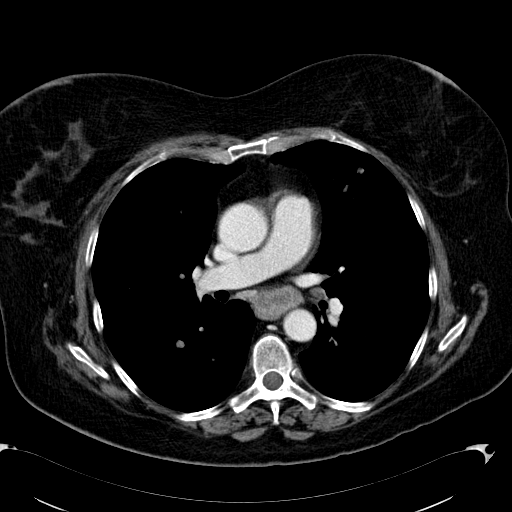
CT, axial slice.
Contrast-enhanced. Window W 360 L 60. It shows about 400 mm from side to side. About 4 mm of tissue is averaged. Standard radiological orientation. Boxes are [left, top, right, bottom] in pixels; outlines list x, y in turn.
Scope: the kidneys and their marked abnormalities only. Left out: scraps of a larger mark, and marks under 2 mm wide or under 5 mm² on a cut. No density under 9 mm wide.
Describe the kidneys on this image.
This slice is about 12 cm above the level of the kidneys and shows no kidney.